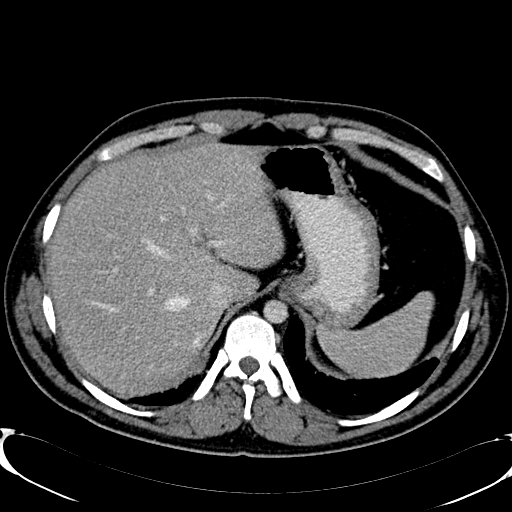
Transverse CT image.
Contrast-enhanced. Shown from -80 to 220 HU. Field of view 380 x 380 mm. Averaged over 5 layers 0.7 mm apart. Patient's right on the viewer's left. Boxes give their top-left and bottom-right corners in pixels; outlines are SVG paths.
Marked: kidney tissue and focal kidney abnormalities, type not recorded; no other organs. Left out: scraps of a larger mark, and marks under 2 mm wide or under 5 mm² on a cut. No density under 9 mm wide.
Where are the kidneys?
This slice is roughly 3 cm above the level of the kidneys and shows no kidney.
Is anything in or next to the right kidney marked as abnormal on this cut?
No.
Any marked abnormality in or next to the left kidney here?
No.